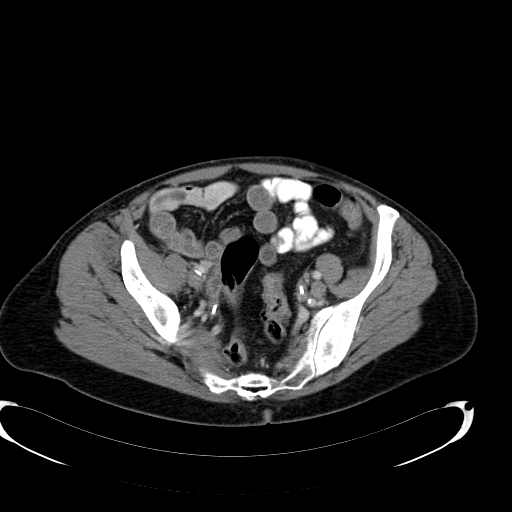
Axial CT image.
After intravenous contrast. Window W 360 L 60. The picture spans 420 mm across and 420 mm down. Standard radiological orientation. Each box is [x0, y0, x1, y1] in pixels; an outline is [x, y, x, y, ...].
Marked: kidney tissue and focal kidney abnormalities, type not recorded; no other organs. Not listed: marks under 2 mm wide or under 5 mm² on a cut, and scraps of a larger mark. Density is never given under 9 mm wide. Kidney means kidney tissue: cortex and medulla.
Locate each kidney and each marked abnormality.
No kidney is on this slice, which lies roughly 12 cm below the level of the kidneys.